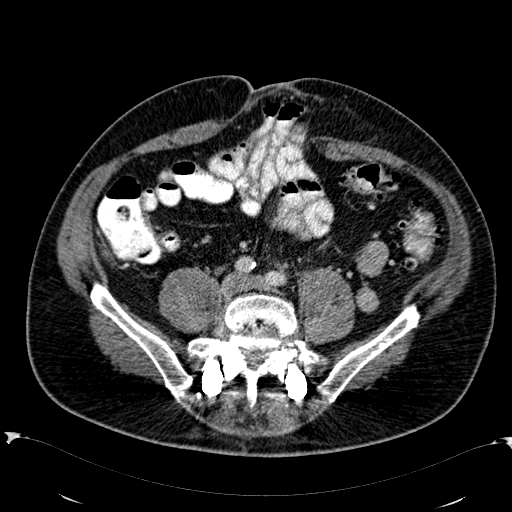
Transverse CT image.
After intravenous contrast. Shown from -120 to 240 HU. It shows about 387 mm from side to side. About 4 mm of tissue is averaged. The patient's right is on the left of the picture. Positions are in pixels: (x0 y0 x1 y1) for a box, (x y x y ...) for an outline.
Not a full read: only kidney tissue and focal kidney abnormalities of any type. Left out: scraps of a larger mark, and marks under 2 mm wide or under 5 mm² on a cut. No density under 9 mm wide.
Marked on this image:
No kidney is on this slice, which lies about 5 cm below the level of the kidneys.